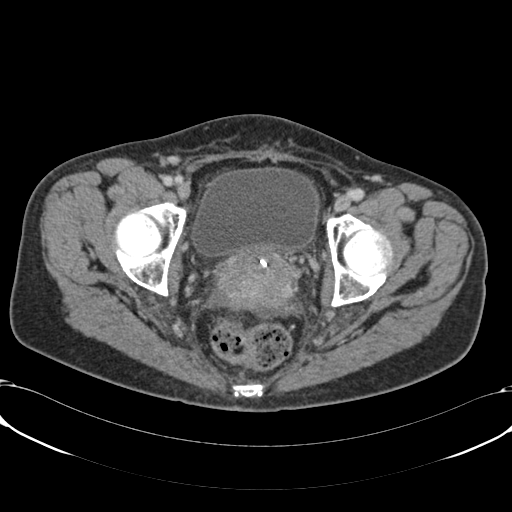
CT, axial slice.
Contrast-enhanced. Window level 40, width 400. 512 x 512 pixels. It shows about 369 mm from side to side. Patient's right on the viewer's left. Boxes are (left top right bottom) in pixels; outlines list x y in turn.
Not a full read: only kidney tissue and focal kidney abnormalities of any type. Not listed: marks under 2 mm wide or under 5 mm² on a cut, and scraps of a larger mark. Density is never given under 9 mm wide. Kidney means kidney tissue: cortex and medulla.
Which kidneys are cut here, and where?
No kidney is on this slice, which lies about 15 cm below the level of the kidneys.
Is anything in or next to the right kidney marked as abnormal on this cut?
No.
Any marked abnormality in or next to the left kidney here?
No.